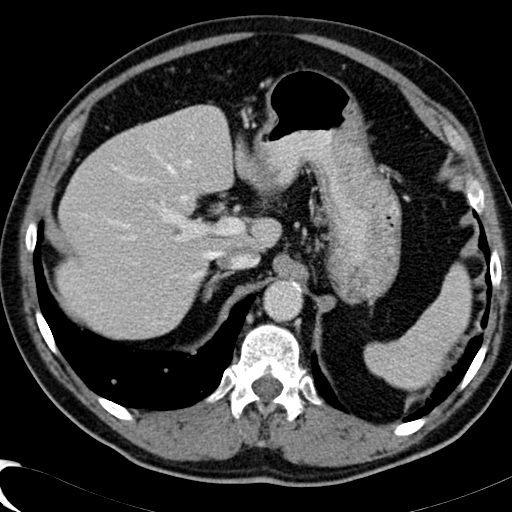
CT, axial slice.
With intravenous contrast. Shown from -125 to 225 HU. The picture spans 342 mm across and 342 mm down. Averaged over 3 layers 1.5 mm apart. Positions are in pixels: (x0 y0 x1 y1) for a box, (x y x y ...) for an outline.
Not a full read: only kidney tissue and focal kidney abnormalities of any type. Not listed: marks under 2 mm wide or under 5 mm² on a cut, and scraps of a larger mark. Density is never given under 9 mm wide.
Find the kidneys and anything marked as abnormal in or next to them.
This slice is less than 3 cm above the level of the kidneys and shows no kidney.